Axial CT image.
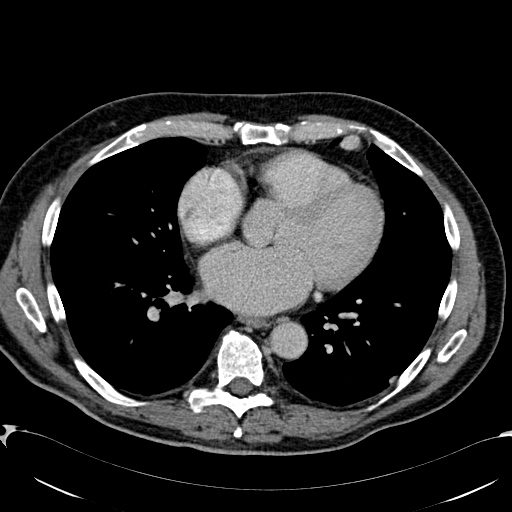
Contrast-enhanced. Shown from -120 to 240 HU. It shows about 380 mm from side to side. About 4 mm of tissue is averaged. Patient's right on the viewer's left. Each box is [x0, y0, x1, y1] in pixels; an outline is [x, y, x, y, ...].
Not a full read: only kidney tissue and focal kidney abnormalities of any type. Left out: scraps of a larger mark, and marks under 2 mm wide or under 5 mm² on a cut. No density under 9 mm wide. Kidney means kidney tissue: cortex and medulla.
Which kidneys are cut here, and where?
This slice is roughly 12 cm above the level of the kidney and shows no kidney.
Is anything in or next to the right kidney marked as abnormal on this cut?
No.
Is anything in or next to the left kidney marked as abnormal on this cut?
No.